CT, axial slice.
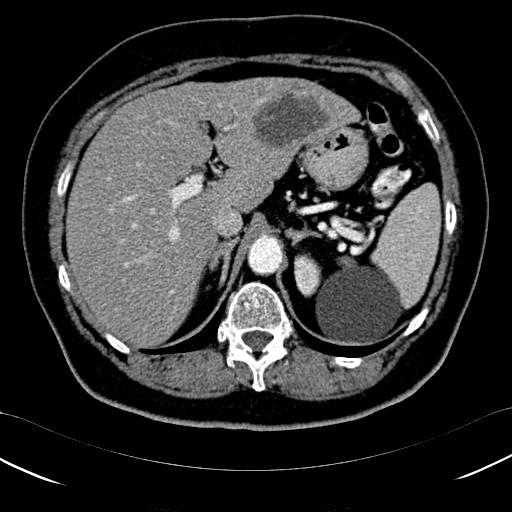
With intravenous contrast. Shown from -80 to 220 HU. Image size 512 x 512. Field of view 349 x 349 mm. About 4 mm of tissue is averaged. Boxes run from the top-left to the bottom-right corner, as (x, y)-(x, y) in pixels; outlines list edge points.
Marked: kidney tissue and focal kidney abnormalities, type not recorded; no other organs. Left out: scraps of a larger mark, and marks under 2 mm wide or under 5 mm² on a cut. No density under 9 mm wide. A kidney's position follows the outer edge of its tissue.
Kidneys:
No right kidney on this image. Left kidney tissue: outline (300, 258) (305, 258) (312, 262) (316, 266) (318, 271) (318, 283) (315, 287) (314, 292) (311, 295) (303, 295) (301, 293) (301, 291) (299, 290) (296, 283) (295, 263).
5.9 x 5.3 cm abnormality of the left kidney, outline (360, 267) (373, 268) (386, 277) (396, 290) (399, 304) (402, 308) (402, 313) (393, 327) (384, 336) (377, 340) (362, 343) (348, 343) (329, 339) (325, 336) (322, 331) (316, 315) (316, 302) (321, 289) (330, 277) (334, 274) (344, 269); mean about 10 HU, near water density, hypodense to the adjacent parenchyma (130 HU).